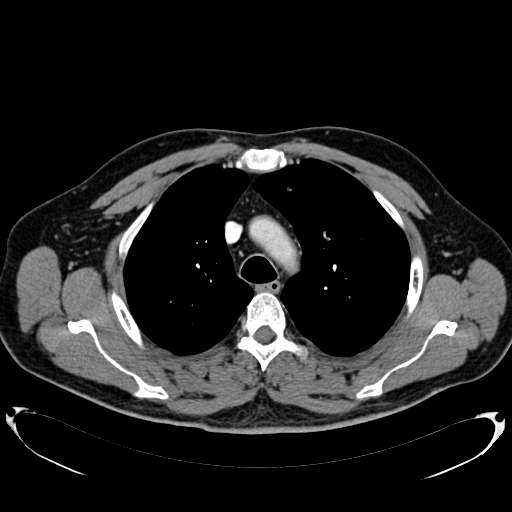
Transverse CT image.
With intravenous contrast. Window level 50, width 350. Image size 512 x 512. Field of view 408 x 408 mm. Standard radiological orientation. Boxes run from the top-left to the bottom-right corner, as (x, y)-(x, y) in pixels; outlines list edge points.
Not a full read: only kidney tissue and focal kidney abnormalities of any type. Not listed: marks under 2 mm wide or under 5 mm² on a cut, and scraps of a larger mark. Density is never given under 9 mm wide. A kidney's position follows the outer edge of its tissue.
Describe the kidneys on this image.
This slice is roughly 24 cm above the level of the kidneys and shows no kidney.